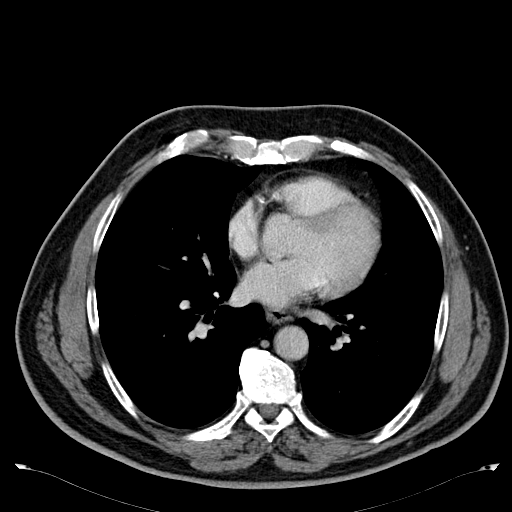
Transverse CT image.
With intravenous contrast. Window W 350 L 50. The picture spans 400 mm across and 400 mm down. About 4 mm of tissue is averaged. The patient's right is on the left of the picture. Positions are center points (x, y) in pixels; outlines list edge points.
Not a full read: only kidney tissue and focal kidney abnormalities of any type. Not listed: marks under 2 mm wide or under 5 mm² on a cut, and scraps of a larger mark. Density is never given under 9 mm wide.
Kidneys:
No kidney is on this slice, which lies about 11 cm above the level of the kidneys.